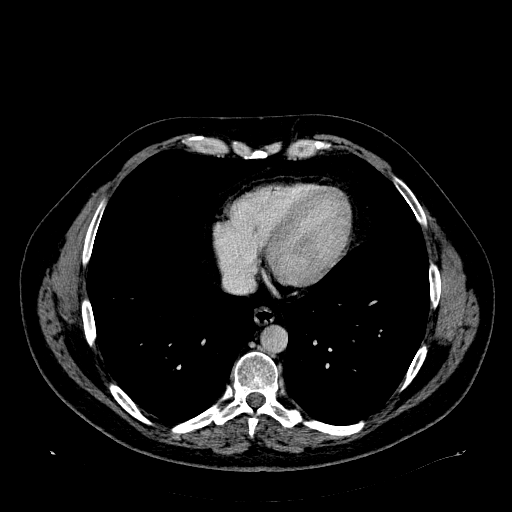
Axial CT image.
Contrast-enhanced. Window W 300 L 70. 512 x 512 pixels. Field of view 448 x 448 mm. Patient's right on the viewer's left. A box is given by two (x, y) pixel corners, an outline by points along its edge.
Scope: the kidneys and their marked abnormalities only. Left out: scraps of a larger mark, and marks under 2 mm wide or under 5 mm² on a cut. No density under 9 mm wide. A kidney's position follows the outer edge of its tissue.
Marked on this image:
This slice is about 9 cm above the level of the kidneys and shows no kidney.